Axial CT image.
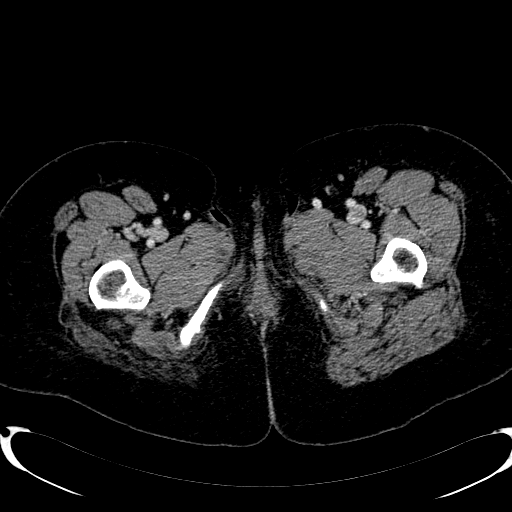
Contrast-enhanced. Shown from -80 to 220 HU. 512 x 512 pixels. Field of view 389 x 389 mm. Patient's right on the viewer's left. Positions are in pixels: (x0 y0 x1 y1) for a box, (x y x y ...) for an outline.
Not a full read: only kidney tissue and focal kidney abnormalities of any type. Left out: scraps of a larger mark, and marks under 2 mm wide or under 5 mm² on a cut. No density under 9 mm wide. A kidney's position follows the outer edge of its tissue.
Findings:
No kidney is on this slice, which lies about 24 cm below the level of the kidneys.